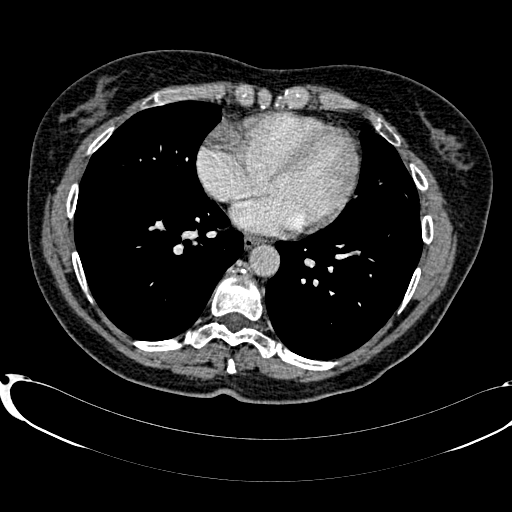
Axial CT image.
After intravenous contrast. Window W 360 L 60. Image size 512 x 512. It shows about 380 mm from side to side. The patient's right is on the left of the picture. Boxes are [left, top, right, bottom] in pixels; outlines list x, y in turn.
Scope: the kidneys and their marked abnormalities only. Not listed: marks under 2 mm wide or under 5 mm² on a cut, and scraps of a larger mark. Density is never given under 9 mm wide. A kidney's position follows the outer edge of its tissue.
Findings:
The slice lies above the level of the kidneys, by roughly 12 cm; no kidney tissue is cut.